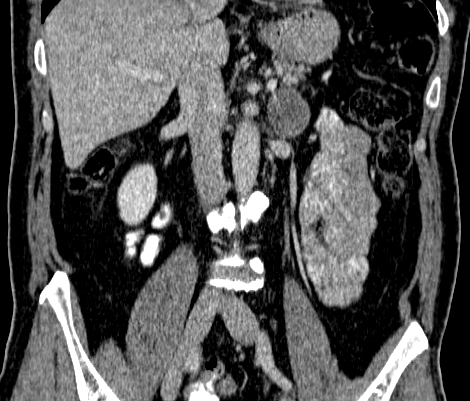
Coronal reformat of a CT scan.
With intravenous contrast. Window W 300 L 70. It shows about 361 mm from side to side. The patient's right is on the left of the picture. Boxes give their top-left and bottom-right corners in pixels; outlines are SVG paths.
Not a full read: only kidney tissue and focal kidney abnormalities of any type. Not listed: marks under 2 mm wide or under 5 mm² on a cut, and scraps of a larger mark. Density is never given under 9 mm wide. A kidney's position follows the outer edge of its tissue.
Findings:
Right kidney tissue: outline M139 164H150L154 169L156 176V197L146 218L140 223L129 225L124 222L120 215L118 202L119 190L126 174Z. The left kidney is not seen on this cut.
The right kidney shows no marked focal lesion here.